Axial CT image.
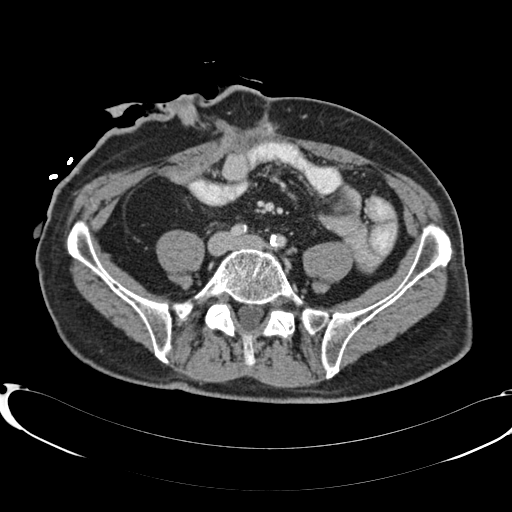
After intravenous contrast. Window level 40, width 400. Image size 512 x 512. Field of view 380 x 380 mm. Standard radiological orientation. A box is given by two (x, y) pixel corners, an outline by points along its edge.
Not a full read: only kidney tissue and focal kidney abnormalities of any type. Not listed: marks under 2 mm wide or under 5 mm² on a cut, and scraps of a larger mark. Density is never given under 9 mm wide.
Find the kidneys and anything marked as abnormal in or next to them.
The slice lies below the level of the kidney, by roughly 3 cm; no kidney tissue is cut.